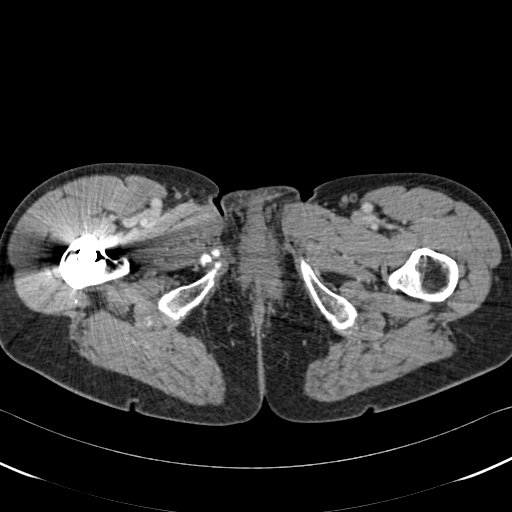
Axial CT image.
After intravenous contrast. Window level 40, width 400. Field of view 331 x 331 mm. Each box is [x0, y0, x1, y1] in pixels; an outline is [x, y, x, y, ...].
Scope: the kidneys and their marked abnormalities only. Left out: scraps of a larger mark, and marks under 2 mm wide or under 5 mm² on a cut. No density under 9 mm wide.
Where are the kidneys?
No kidney is on this slice, which lies roughly 16 cm below the level of the kidneys.
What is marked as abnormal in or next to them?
None.